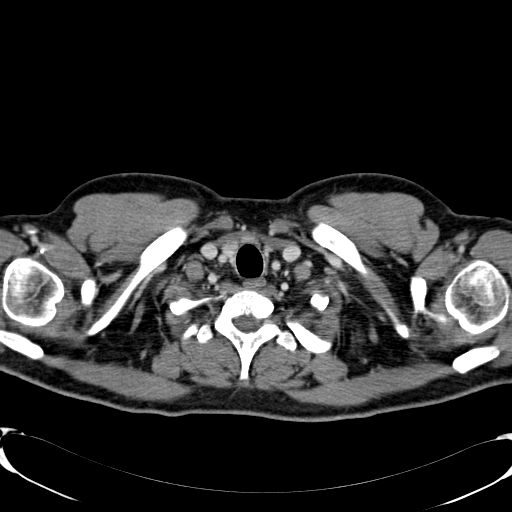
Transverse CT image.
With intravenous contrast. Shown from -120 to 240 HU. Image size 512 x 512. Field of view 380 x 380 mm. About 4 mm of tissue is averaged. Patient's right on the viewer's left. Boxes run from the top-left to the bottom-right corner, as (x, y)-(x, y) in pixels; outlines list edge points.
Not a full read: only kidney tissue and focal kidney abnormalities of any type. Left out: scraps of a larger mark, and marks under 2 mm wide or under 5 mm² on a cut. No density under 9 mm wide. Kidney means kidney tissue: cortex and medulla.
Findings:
No kidney is on this slice, which lies about 25 cm above the level of the kidneys.